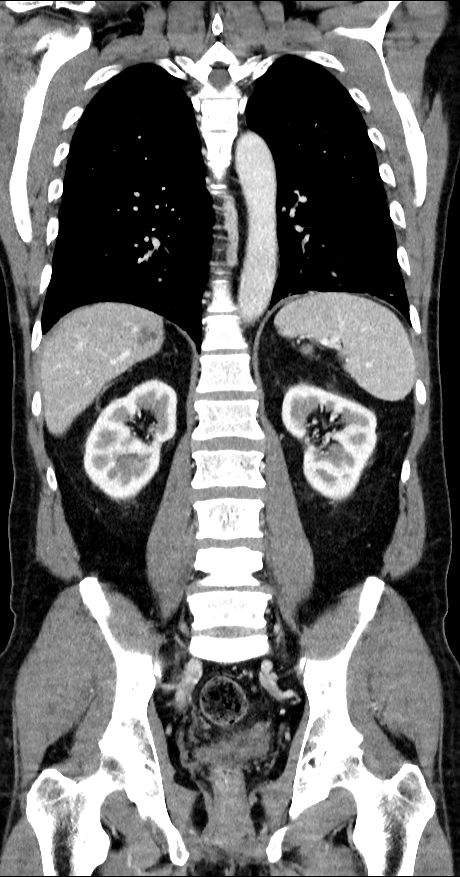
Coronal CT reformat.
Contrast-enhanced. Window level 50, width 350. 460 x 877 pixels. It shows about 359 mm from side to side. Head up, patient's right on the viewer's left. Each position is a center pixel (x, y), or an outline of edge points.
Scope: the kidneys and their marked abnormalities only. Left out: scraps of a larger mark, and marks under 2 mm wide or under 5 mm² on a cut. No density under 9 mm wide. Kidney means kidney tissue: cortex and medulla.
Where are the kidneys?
Right kidney tissue: outline (150, 380) (162, 381) (169, 385) (176, 393) (176, 431) (172, 439) (164, 442) (161, 445) (159, 451) (158, 468) (146, 486) (143, 487) (135, 497) (129, 499) (116, 499) (110, 497) (97, 486) (86, 472) (84, 466) (84, 454) (86, 450) (87, 437) (101, 412) (108, 405) (114, 400) (127, 395) (137, 386). Left kidney tissue: outline (298, 384) (314, 385) (331, 393) (355, 401) (370, 410) (375, 416) (375, 433) (377, 439) (374, 450) (369, 461) (362, 471) (359, 481) (355, 488) (347, 497) (343, 499) (335, 500) (326, 497) (316, 491) (308, 482) (304, 472) (304, 454) (306, 446) (313, 445) (320, 450) (327, 451) (336, 442) (333, 439) (334, 433) (340, 431) (343, 428) (342, 418) (340, 415) (336, 415) (333, 414) (331, 411) (328, 411) (325, 407) (320, 407) (314, 411) (307, 419) (306, 440) (299, 440) (293, 436) (287, 430) (283, 422) (283, 401) (287, 390) (291, 386).
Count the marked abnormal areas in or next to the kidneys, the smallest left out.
None.
No lesion is recorded in either kidney on this cut.